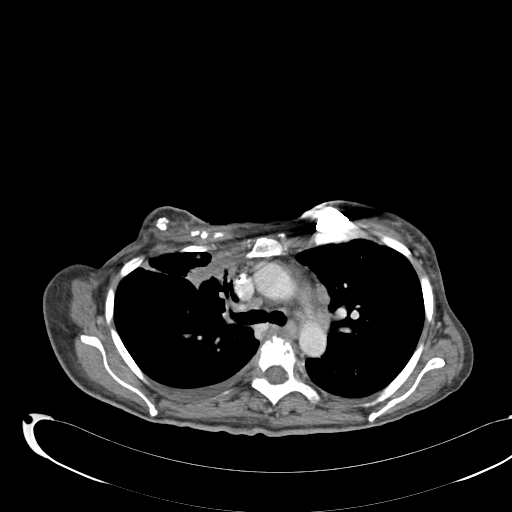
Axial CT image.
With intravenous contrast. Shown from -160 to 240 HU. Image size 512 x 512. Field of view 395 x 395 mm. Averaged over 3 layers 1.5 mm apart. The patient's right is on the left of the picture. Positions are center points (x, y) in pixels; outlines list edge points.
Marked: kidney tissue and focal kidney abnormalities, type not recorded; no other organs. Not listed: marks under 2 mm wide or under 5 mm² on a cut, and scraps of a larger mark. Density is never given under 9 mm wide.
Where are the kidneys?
No kidney is on this slice, which lies roughly 14 cm above the level of the kidneys.
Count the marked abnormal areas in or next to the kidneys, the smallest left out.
None.